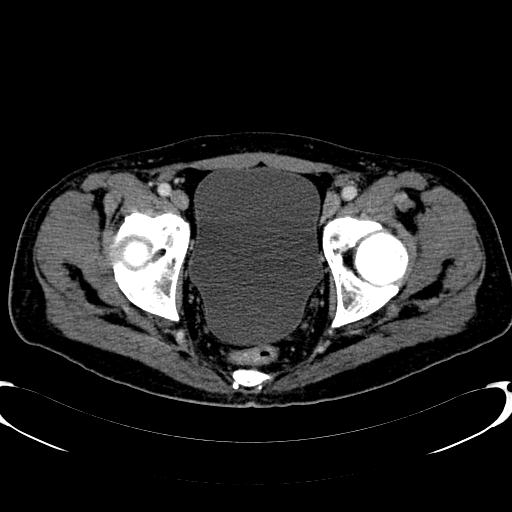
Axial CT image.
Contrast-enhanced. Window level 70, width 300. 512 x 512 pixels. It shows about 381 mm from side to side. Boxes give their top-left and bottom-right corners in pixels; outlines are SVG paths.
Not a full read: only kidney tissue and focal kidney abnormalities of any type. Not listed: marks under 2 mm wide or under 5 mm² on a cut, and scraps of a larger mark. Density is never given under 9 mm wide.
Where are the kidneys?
No kidney is on this slice, which lies roughly 17 cm below the level of the kidneys.
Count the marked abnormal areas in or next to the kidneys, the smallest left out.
None.